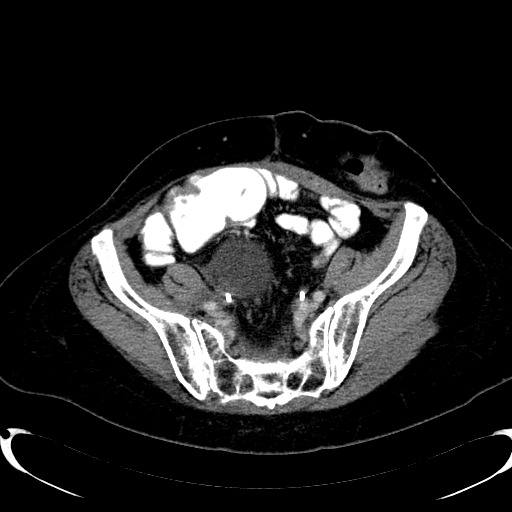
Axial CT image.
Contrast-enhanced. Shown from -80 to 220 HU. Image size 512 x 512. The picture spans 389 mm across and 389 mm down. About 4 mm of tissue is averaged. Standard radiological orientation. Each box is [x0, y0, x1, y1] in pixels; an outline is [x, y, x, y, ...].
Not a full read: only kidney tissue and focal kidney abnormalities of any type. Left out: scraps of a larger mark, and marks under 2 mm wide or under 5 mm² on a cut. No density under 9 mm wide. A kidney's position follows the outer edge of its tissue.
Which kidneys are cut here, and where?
No kidney is on this slice, which lies roughly 10 cm below the level of the kidneys.
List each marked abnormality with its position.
None.